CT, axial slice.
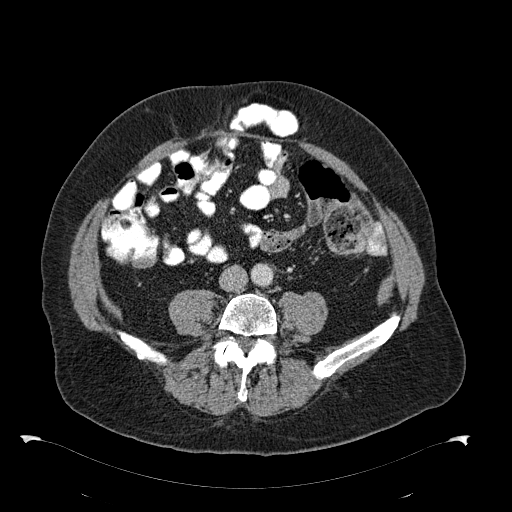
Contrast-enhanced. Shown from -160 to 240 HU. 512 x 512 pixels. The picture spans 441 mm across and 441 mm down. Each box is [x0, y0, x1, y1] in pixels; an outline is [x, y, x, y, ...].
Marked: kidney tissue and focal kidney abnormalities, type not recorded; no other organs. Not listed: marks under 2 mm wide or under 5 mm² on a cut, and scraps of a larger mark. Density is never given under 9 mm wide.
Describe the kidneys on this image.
This slice is roughly 4 cm below the level of the kidneys and shows no kidney.